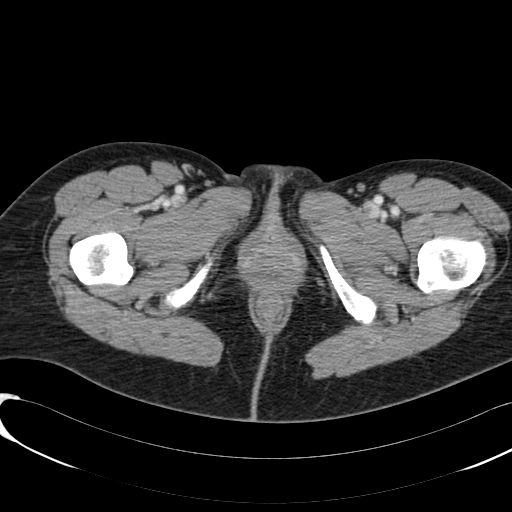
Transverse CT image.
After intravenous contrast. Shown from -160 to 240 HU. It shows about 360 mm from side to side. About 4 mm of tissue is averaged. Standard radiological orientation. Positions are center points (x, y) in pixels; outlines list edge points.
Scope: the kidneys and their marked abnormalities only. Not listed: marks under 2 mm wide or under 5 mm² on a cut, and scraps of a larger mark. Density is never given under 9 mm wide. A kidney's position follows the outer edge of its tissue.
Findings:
No kidney is on this slice, which lies roughly 21 cm below the level of the kidneys.